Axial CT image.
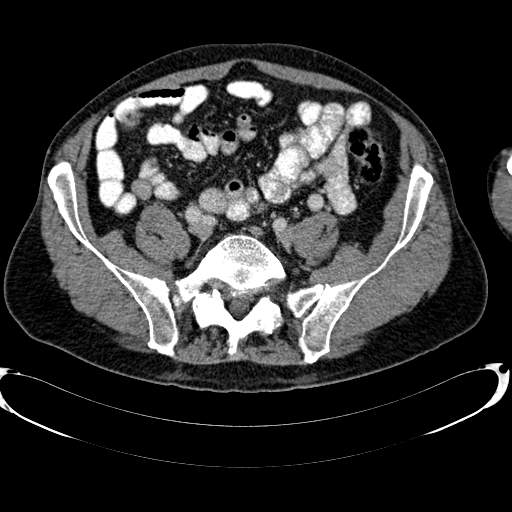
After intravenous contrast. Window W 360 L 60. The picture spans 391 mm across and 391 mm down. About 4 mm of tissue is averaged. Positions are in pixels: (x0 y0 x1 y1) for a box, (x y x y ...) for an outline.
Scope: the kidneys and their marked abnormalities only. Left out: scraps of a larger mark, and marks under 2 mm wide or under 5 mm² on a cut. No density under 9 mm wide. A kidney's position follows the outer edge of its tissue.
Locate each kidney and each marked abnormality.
This slice is about 6 cm below the level of the kidneys and shows no kidney.